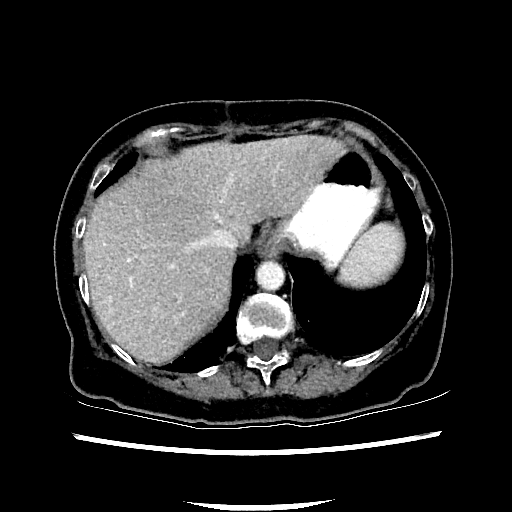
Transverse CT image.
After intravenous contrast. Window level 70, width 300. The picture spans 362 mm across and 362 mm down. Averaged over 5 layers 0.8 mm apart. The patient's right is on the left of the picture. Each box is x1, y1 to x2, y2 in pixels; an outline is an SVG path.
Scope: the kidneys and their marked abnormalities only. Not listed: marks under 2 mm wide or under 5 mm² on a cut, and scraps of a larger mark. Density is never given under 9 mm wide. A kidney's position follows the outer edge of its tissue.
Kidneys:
No kidney is on this slice, which lies roughly 4 cm above the level of the kidneys.